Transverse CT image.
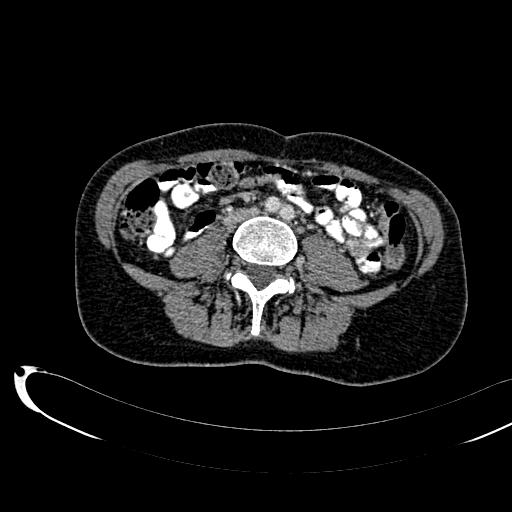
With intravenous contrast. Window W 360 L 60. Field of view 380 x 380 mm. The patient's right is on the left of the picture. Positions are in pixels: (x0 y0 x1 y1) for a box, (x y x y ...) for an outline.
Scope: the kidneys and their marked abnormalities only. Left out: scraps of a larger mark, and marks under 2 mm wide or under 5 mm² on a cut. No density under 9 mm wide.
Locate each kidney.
The slice lies below the level of the kidneys, by about 3 cm; no kidney tissue is cut.
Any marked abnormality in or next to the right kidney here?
No.
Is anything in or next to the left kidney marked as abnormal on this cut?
No.